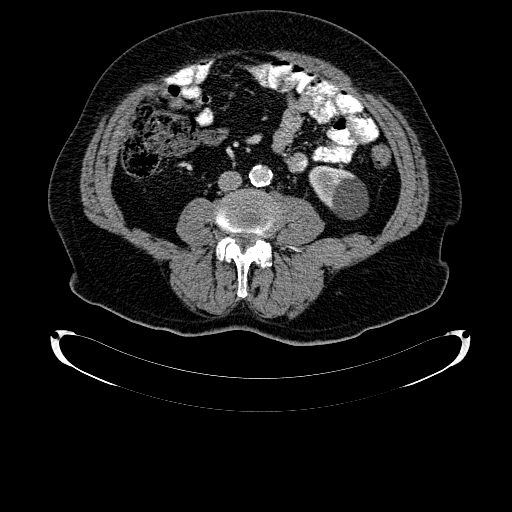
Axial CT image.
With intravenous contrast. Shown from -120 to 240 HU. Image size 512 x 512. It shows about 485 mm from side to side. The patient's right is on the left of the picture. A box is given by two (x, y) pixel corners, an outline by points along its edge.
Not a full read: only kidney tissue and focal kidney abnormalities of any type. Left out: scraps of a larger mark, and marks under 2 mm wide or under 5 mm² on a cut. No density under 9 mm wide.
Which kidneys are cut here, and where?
The right kidney is not seen on this cut. Left kidney tissue: outline (316, 167) (332, 167) (347, 171) (354, 175) (352, 178) (347, 178) (342, 181) (333, 191) (332, 207) (321, 201) (321, 199) (317, 195) (309, 182) (309, 173), at the level of its lower pole.
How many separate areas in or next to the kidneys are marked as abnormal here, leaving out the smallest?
One.
- Lesion of the left kidney, posterolateral part, 42 x 37 mm, outline (352, 177) (357, 177) (364, 183) (367, 190) (369, 207) (368, 210) (357, 219) (342, 219) (338, 217) (332, 208) (332, 192) (341, 181) (346, 178); attenuation near 10 HU, near water density.